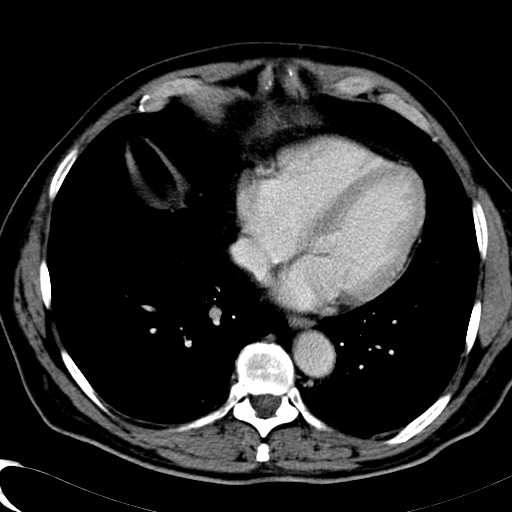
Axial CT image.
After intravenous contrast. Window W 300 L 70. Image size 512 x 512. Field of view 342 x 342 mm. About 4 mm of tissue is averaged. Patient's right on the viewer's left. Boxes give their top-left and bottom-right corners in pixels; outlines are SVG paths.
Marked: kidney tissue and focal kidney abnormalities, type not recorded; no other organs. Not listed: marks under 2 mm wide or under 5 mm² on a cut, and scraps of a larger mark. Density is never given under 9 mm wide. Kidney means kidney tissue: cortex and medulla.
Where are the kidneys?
This slice is about 9 cm above the level of the kidneys and shows no kidney.
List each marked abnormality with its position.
None.